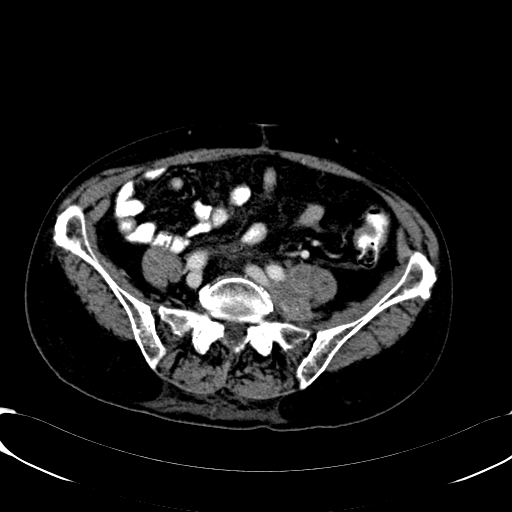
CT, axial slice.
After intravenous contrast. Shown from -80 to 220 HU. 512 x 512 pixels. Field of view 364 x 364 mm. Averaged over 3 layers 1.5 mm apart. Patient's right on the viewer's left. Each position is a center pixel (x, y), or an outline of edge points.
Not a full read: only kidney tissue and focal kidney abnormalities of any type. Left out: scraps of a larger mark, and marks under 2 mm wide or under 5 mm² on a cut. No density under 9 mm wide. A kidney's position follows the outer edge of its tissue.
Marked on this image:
The slice lies below the level of the kidneys, by about 4 cm; no kidney tissue is cut.